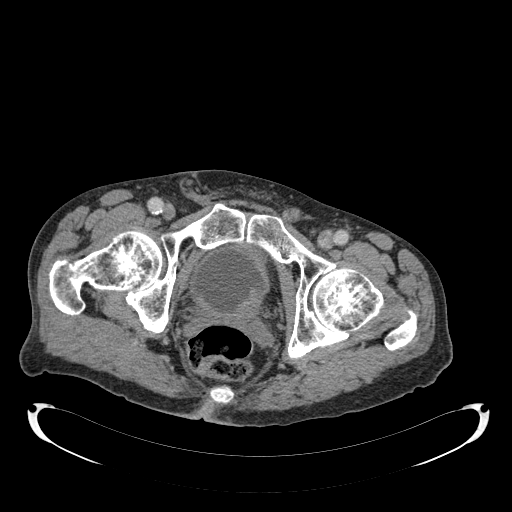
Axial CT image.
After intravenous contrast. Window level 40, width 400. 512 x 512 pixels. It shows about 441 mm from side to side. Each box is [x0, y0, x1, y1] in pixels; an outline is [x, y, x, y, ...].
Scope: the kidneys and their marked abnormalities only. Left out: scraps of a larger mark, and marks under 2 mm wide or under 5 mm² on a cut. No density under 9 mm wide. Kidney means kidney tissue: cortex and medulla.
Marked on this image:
No kidney is on this slice, which lies roughly 14 cm below the level of the kidneys.